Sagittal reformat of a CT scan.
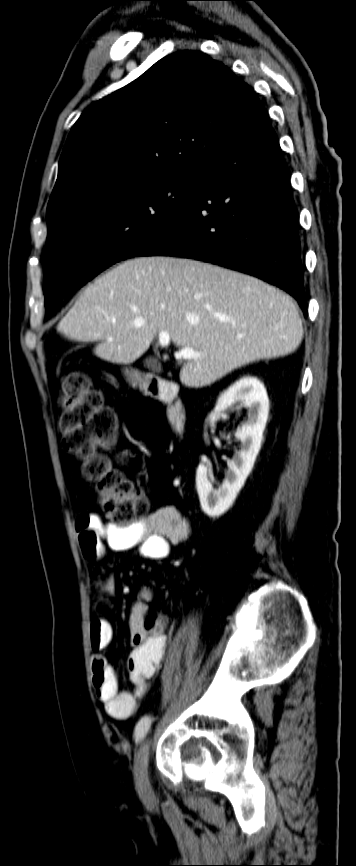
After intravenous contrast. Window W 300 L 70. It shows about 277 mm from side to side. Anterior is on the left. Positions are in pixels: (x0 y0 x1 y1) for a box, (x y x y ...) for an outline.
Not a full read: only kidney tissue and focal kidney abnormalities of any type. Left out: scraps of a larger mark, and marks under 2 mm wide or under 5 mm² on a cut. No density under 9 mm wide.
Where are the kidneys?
Right kidney (194 374 272 520).
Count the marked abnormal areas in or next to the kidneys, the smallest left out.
None.
No focal abnormality is marked in the right kidney on this image.